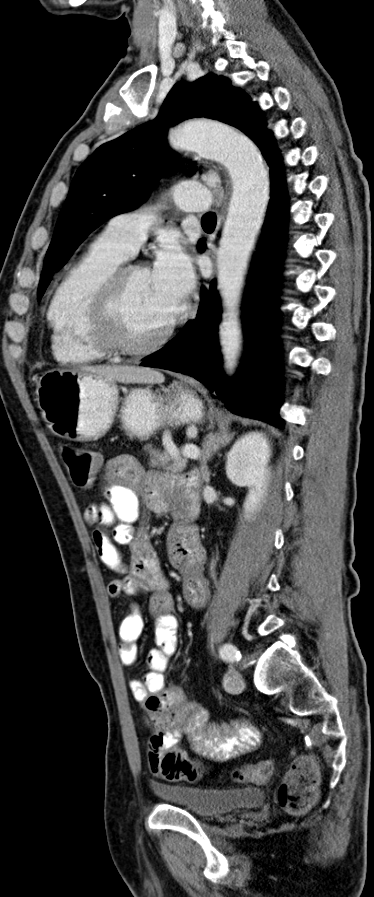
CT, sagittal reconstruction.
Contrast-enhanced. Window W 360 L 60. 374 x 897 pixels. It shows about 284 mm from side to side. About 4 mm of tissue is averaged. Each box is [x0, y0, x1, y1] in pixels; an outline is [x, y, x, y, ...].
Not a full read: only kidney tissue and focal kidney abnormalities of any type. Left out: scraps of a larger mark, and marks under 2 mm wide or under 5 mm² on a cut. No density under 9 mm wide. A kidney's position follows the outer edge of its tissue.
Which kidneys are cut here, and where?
The left renal parenchyma is at [225, 430, 272, 516].
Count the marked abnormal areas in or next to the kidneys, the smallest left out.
None.
No focal abnormality is marked in the left kidney on this image.